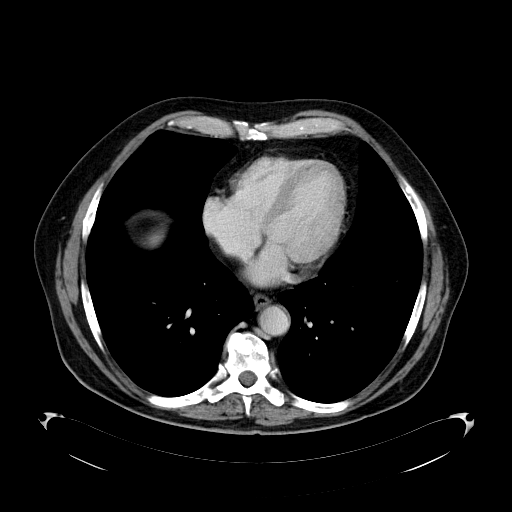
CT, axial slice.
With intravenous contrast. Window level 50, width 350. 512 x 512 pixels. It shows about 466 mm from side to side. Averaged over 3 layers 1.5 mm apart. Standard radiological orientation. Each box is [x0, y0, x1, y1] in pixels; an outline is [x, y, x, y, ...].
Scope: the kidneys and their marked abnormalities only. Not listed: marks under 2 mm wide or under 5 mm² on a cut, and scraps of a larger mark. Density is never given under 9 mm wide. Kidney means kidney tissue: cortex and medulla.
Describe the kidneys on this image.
This slice is about 12 cm above the level of the kidneys and shows no kidney.